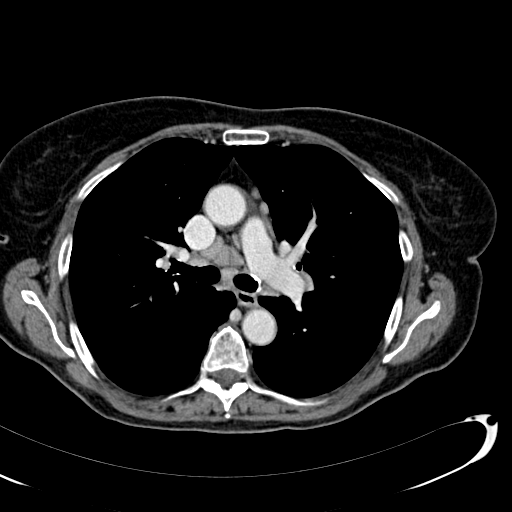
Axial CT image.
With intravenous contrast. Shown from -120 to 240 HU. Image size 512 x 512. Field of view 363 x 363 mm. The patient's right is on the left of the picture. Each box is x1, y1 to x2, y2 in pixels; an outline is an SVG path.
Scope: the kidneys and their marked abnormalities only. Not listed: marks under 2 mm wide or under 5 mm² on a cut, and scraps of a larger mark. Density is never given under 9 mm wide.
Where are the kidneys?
This slice is about 16 cm above the level of the kidneys and shows no kidney.
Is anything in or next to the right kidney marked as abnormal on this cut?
No.
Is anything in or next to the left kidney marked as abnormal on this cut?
No.